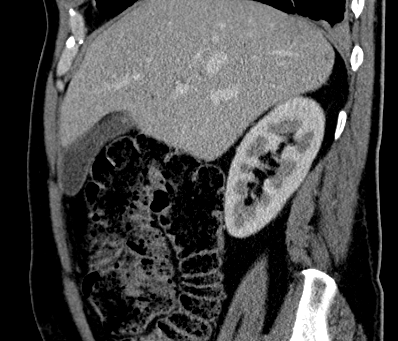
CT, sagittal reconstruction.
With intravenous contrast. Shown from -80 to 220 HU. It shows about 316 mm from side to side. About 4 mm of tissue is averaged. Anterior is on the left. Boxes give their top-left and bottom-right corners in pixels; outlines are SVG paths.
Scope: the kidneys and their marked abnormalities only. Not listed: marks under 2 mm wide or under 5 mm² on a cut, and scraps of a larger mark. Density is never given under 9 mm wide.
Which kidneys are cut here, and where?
Right kidney x1=222 y1=95 x2=327 y2=239.
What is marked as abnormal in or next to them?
No focal abnormality is marked in the right kidney on this image.